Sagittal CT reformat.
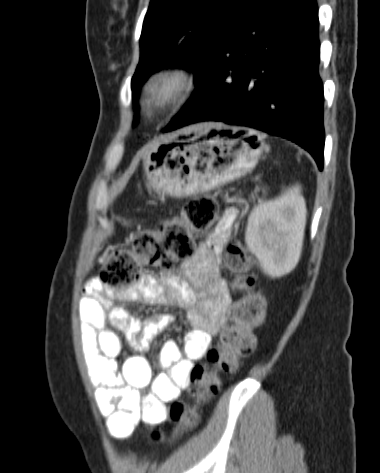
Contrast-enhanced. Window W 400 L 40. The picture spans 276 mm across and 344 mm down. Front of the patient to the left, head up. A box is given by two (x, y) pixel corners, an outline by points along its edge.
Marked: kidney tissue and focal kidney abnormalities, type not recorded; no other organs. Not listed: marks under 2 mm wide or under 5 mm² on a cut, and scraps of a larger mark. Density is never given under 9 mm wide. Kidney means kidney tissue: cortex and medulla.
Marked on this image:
Left kidney tissue: outline (294, 186) (299, 187) (302, 190) (306, 201) (306, 222) (304, 227) (302, 251) (298, 262) (290, 272) (290, 274) (283, 275) (281, 277) (270, 277) (261, 271) (258, 263) (254, 259) (254, 255) (246, 246) (245, 237) (249, 224) (249, 216) (257, 206) (258, 202) (262, 200) (271, 200) (276, 198) (281, 195) (284, 191).
No lesion is recorded in the left kidney on this cut.